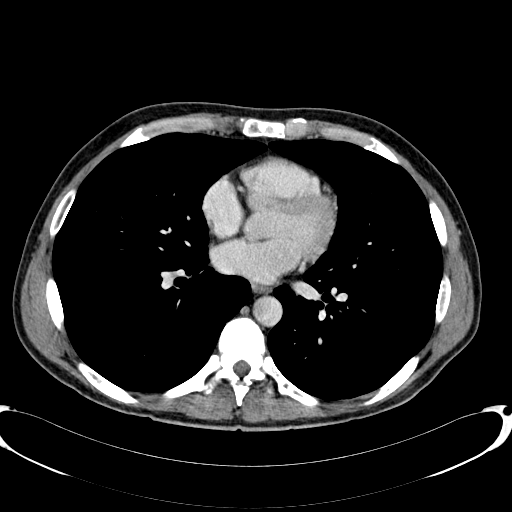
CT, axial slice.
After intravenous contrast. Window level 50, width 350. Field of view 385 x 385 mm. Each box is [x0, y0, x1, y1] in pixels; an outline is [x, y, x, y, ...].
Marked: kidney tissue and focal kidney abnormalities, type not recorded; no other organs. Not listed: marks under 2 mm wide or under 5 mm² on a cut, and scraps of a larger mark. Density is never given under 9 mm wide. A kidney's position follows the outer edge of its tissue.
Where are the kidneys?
The slice lies above the level of the kidneys, by about 13 cm; no kidney tissue is cut.
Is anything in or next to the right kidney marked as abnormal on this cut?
No.
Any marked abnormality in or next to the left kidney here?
No.